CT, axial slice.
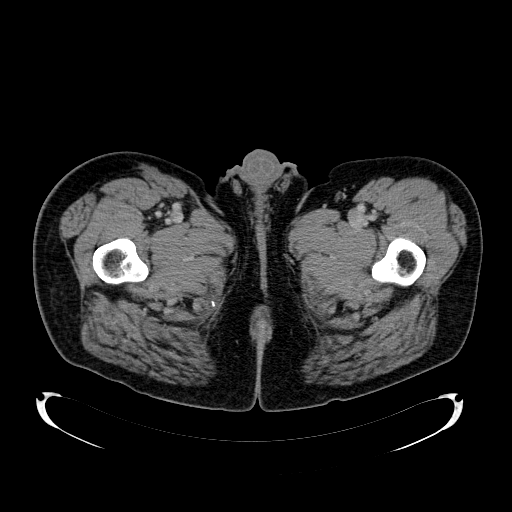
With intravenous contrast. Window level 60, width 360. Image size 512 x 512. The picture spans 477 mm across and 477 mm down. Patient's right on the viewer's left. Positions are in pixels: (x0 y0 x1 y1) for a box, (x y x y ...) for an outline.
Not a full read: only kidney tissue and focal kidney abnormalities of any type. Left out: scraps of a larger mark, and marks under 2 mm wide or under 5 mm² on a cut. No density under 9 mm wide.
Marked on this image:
The slice lies below the level of the kidneys, by about 27 cm; no kidney tissue is cut.